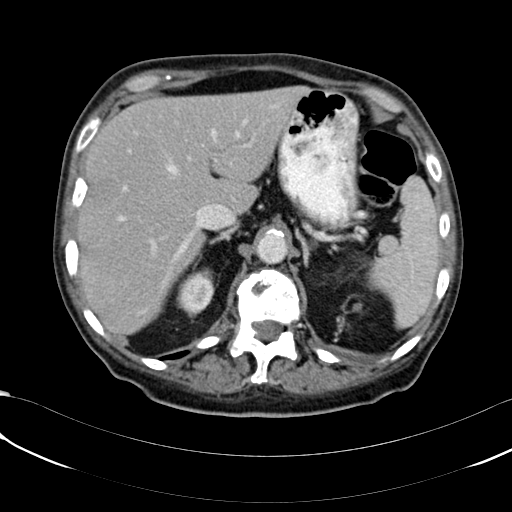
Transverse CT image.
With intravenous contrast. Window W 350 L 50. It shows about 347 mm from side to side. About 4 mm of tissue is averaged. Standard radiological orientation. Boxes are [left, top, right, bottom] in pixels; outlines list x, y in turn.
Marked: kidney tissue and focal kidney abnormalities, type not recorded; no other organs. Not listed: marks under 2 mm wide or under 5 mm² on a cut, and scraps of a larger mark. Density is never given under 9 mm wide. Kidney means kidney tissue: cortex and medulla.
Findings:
Right kidney tissue: [177, 271, 214, 313]; the slice crosses its upper pole. This cut lies at the very end of the left kidney.
No focal abnormality is recorded in the right kidney on this cut.